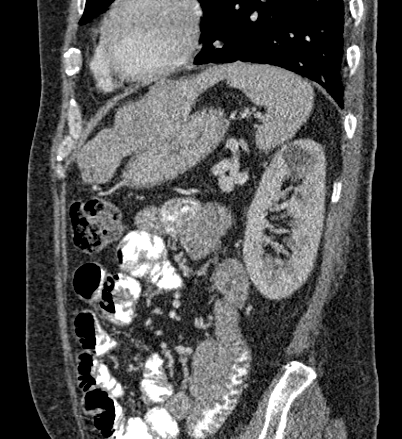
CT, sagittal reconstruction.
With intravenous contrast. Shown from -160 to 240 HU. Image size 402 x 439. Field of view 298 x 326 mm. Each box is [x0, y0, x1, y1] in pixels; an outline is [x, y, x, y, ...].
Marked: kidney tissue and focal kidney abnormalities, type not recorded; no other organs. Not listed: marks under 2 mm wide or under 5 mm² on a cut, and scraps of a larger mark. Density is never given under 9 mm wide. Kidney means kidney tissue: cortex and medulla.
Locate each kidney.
Left kidney tissue: outline [296, 140, 315, 141, 321, 146, 325, 155, 325, 206, 324, 212, 322, 214, 322, 228, 320, 231, 319, 247, 316, 253, 315, 262, 310, 274, 302, 286, 282, 300, 271, 300, 266, 298, 259, 292, 246, 267, 246, 262, 243, 256, 243, 246, 246, 233, 247, 215, 249, 206, 254, 200, 260, 187, 260, 181, 268, 171, 275, 154, 284, 149, 282, 155, 288, 168, 291, 171, 299, 170, 302, 167, 308, 167, 313, 164, 313, 158, 306, 150, 300, 149, 297, 145, 291, 145, 291, 142].
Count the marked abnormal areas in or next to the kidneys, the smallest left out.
One.
Focal lesion of the left kidney, upper pole, 24 x 19 mm, at [281, 144, 314, 172]; about 10 HU inside, lower than the kidney tissue beside it (about 75 HU).